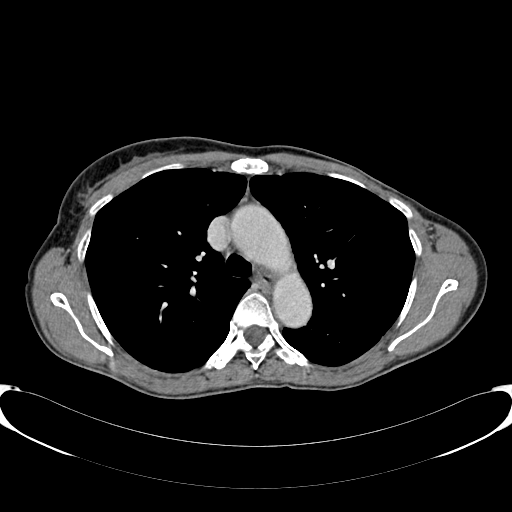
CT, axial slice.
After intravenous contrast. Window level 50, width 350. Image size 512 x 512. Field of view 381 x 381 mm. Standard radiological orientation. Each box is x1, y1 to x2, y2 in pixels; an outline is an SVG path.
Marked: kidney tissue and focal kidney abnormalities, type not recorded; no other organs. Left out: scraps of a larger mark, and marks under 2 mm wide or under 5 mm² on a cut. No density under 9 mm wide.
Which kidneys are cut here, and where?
This slice is roughly 16 cm above the level of the kidneys and shows no kidney.
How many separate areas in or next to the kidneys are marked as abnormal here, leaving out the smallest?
None.